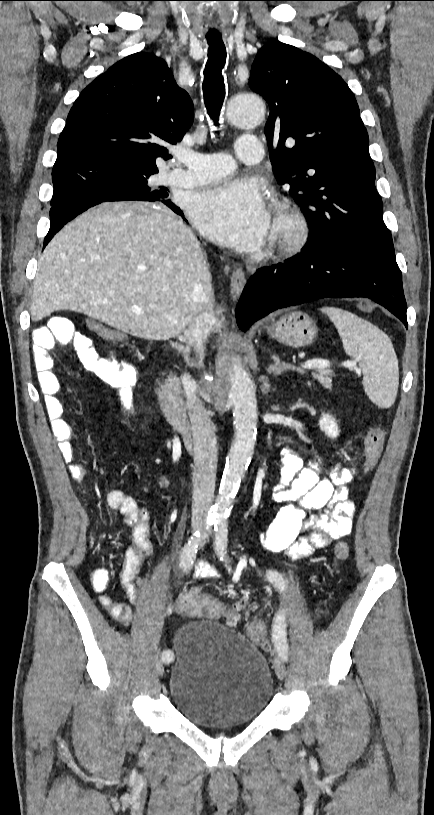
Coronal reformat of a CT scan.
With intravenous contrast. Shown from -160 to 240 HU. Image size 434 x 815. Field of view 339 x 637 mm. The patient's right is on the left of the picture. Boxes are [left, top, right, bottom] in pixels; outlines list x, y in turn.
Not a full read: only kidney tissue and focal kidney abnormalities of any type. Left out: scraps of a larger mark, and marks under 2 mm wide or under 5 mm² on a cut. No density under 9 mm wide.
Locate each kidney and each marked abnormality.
The right kidney is not seen on this cut. Left kidney tissue: outline [321, 413, 332, 413, 332, 415, 336, 419, 339, 430, 339, 435, 337, 438, 331, 438, 326, 435, 319, 428, 319, 418, 321, 416].
No focal abnormality is marked in the left kidney on this image.